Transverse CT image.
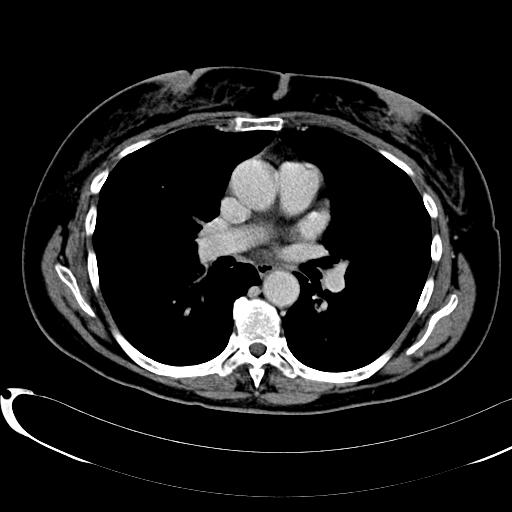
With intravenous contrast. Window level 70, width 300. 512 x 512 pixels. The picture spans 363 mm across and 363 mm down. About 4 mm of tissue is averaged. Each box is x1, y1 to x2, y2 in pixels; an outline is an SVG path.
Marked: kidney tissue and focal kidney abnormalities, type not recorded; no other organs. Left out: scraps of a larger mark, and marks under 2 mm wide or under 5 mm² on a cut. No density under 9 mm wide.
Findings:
The slice lies above the level of the kidneys, by roughly 13 cm; no kidney tissue is cut.